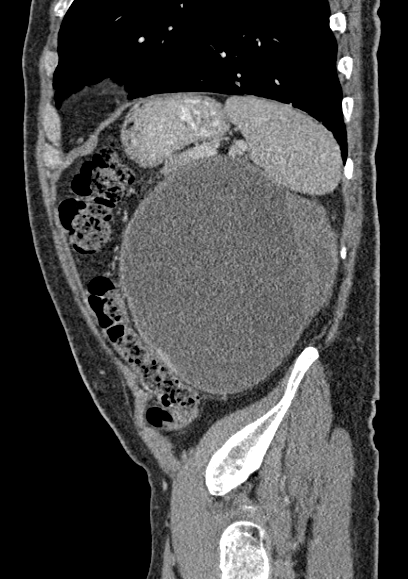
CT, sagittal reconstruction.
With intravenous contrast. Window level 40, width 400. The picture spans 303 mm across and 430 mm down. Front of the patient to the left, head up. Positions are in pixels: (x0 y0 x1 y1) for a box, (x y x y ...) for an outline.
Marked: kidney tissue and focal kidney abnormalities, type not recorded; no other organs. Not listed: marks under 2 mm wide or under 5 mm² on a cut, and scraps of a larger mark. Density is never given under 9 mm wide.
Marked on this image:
Left kidney tissue: in two parts, (139 334 170 365) and outline (281 187 297 195 305 197 317 204 326 210 331 218 331 229 337 243 339 262 329 297 314 314 307 296 304 283 305 272 299 261 293 229 286 209 286 195).
[{"finding": "focal lesion", "kidney": "left", "size": "175 x 141 mm", "density": "attenuation near 15 HU, near water density", "location": "outline (212 157 233 158 247 162 258 168 265 177 278 184 285 192 285 203 293 227 298 256 305 271 305 287 310 305 314 311 309 323 279 367 266 379 252 388 245 391 233 393 207 392 190 385 178 376 173 367 170 364 168 364 166 359 163 358 161 353 157 351 154 347 152 347 151 344 136 330 133 322 133 316 128 295 122 284 120 275 120 256 125 233 136 212 145 199 166 178 179 171 189 163)"}]